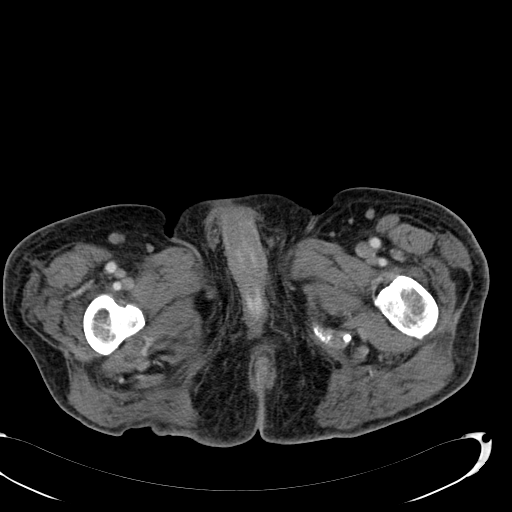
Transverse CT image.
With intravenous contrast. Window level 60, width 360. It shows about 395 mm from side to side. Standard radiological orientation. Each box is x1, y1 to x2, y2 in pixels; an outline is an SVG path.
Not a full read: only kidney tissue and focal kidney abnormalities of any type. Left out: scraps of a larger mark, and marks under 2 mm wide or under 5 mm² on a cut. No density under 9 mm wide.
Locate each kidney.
No kidney is on this slice, which lies about 19 cm below the level of the kidneys.
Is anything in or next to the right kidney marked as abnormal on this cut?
No.
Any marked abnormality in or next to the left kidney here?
No.